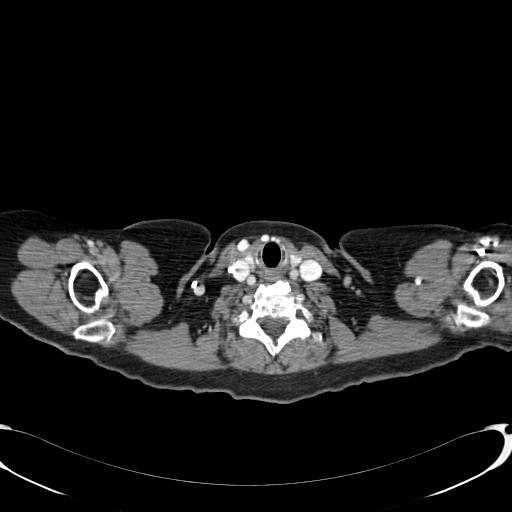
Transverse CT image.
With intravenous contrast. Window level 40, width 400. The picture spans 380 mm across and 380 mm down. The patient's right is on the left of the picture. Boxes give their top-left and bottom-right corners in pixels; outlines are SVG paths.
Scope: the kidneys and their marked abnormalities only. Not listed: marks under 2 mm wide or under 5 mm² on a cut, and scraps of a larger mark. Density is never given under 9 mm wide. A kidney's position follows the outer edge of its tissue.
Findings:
This slice is about 28 cm above the level of the kidneys and shows no kidney.